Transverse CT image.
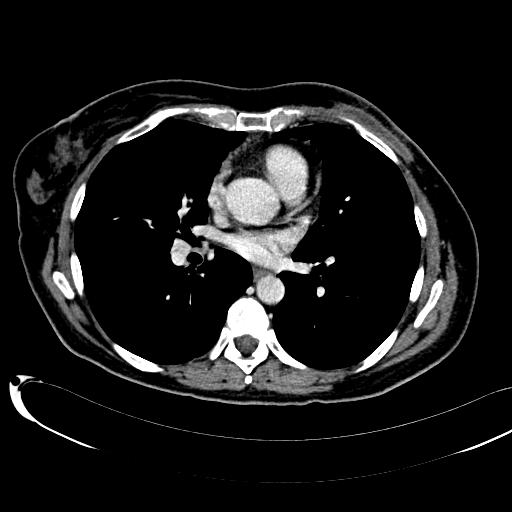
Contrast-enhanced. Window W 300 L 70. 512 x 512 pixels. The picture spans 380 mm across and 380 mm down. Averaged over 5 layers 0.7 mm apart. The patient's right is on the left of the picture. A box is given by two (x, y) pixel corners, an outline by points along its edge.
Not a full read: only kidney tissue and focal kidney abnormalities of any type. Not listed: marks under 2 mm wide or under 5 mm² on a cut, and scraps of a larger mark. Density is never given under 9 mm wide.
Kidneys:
No kidney is on this slice, which lies roughly 11 cm above the level of the kidneys.